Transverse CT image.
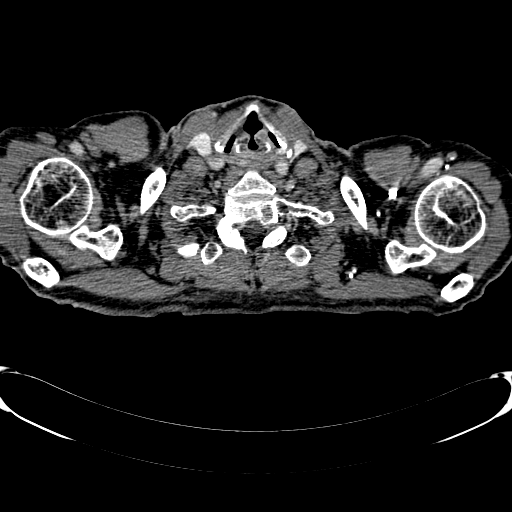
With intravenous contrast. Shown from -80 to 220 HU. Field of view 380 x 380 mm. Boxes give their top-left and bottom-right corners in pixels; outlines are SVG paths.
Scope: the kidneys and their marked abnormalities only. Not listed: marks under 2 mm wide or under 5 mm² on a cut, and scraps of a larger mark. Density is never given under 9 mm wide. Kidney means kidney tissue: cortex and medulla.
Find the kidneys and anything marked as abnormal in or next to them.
The slice lies above the level of the kidneys, by about 28 cm; no kidney tissue is cut.